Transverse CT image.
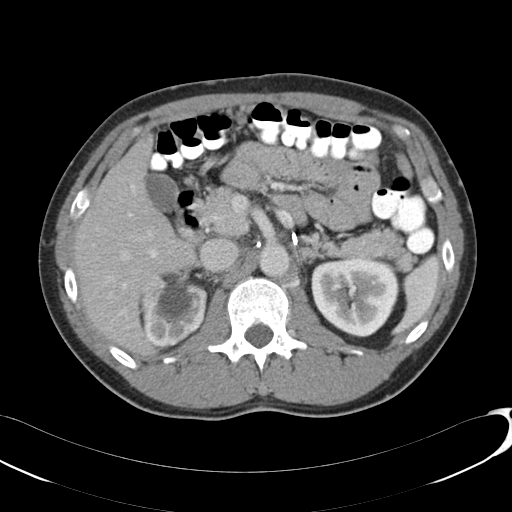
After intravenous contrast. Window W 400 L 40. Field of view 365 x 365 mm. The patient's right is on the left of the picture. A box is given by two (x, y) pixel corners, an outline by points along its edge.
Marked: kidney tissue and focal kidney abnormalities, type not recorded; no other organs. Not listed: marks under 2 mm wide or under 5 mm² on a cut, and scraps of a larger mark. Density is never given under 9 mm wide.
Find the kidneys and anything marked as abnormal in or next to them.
Right kidney tissue: (141, 277)-(208, 348), cut through its upper pole. Left kidney (310, 256)-(400, 339); the slice crosses its upper pole.
No focal abnormality is marked in either kidney on this image.